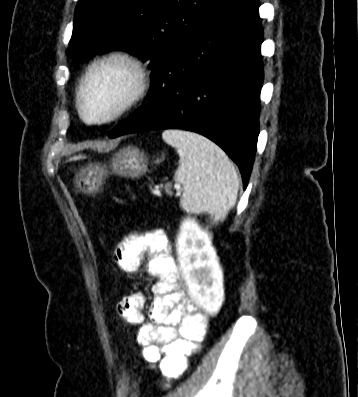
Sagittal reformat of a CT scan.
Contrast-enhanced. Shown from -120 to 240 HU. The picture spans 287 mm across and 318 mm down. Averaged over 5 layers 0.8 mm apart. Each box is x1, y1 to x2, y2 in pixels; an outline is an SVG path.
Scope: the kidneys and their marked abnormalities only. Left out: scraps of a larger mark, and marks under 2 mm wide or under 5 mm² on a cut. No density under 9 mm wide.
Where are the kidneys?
Left kidney tissue: x1=174 y1=216 x2=226 y2=316.
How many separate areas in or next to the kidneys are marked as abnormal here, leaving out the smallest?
None.
No focal abnormality is marked in the left kidney on this image.